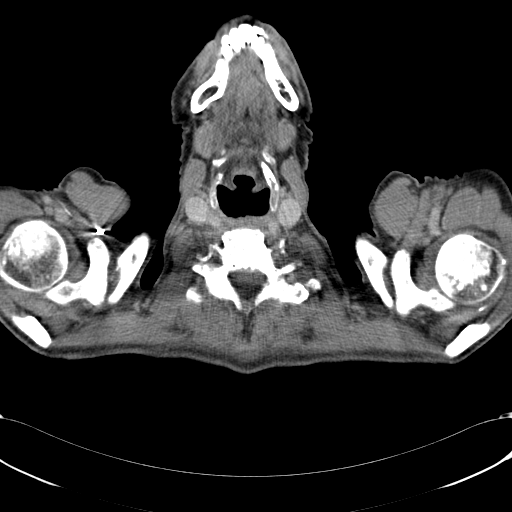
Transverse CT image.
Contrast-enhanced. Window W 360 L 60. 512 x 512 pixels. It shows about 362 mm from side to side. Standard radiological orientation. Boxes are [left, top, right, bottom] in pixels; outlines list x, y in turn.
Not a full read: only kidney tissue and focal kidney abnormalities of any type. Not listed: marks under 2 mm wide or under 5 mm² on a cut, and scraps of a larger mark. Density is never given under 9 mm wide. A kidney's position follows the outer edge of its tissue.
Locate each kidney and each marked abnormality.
This slice is about 31 cm above the level of the kidneys and shows no kidney.